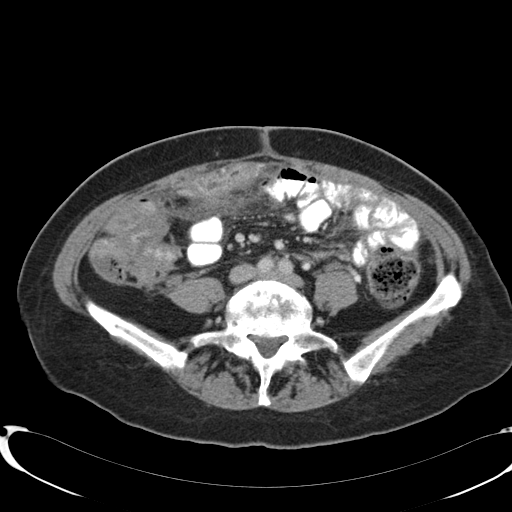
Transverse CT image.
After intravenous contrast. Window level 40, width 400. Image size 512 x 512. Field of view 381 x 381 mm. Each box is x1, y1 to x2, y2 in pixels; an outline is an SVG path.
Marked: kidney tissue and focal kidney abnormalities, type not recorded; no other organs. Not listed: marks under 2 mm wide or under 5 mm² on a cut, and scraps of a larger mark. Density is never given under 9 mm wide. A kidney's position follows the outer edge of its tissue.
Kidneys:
The slice lies below the level of the kidneys, by less than 3 cm; no kidney tissue is cut.